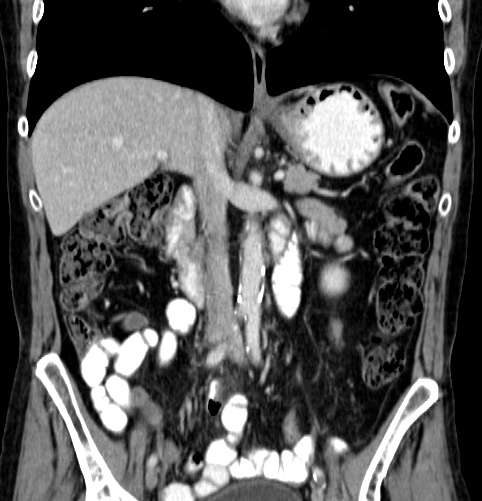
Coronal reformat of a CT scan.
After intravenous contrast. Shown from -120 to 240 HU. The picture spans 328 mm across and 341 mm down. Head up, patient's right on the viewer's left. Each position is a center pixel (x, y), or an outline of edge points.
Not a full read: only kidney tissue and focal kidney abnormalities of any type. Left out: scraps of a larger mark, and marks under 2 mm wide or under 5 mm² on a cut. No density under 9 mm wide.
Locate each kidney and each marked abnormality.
No right kidney on this image. Left kidney tissue: outline (329, 267) (342, 267) (347, 274) (347, 288) (341, 294) (325, 294) (320, 289) (319, 279) (322, 277) (324, 270).
No focal abnormality is marked in the left kidney on this image.